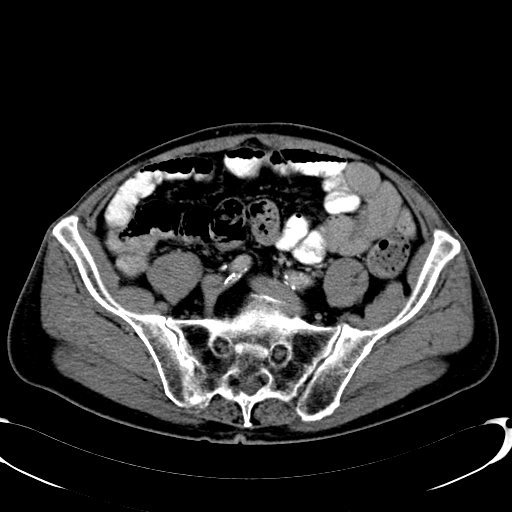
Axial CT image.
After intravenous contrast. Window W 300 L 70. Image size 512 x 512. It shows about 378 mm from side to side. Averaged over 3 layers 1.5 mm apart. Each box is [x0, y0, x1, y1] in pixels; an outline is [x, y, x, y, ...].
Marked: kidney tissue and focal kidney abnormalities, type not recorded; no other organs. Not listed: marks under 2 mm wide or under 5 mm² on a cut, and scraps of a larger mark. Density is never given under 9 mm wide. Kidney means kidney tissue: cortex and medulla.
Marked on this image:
This slice is roughly 5 cm below the level of the kidneys and shows no kidney.